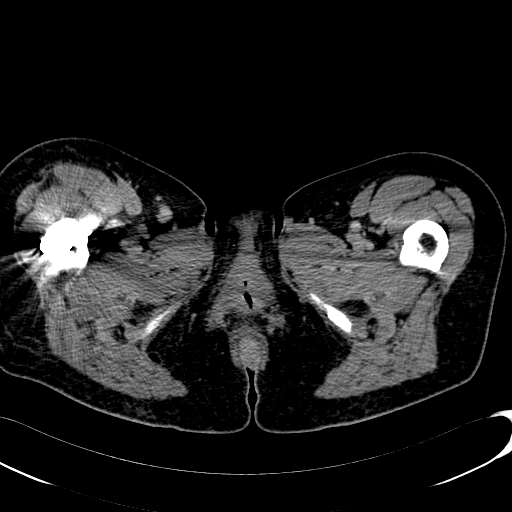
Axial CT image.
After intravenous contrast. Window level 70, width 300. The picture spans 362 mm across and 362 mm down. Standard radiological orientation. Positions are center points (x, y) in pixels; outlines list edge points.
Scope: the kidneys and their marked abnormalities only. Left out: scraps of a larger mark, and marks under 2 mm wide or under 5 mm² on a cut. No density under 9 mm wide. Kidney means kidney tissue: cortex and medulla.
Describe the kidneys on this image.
No kidney is on this slice, which lies roughly 26 cm below the level of the kidneys.